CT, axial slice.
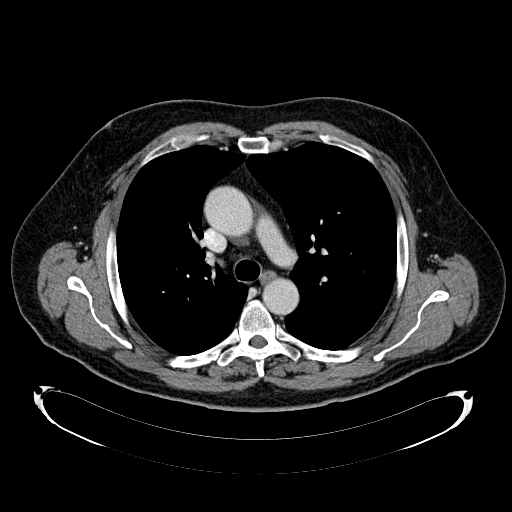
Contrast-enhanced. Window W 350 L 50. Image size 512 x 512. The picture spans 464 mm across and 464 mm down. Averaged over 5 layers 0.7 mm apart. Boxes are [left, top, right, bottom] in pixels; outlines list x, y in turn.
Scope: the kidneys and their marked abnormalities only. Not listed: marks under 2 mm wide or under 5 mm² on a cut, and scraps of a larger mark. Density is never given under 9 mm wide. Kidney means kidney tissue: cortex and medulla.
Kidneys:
The slice lies above the level of the kidneys, by roughly 18 cm; no kidney tissue is cut.